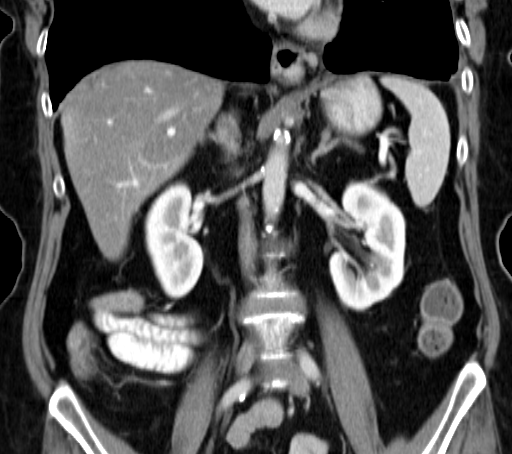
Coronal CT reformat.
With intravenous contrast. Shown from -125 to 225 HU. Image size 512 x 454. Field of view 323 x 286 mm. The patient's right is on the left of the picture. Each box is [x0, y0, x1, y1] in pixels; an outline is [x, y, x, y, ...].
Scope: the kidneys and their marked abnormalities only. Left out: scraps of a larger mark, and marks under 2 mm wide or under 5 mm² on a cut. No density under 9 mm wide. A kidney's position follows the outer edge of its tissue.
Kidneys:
Right kidney tissue: [145, 183, 205, 299]. The left renal parenchyma is at [329, 182, 407, 311].
No abnormality is recorded in either kidney on this cut.